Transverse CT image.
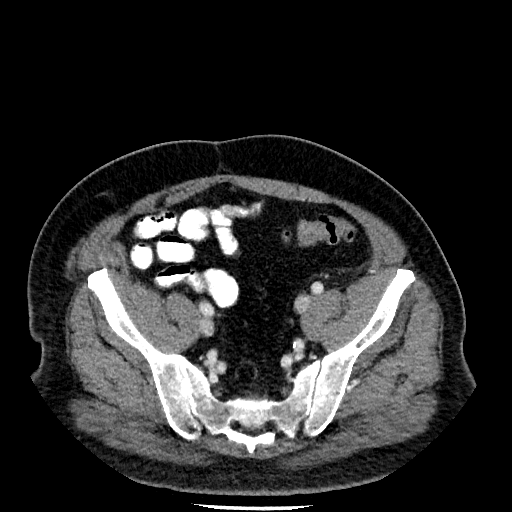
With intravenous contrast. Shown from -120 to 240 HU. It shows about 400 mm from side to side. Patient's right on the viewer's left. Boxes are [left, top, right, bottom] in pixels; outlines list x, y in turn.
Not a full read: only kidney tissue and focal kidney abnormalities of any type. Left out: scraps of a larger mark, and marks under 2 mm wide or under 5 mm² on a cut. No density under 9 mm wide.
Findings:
This slice is roughly 9 cm below the level of the kidney and shows no kidney.